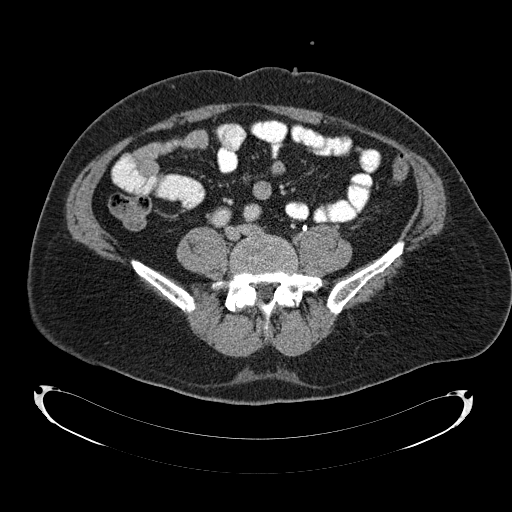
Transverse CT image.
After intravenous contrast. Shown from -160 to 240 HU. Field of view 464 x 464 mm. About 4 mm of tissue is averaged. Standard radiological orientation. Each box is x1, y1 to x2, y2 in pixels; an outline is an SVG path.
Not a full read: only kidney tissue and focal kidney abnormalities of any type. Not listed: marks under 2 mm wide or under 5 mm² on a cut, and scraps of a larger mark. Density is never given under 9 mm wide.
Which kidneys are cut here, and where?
The slice lies below the level of the kidneys, by roughly 5 cm; no kidney tissue is cut.
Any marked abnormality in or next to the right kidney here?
No.
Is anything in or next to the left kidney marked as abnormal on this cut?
No.